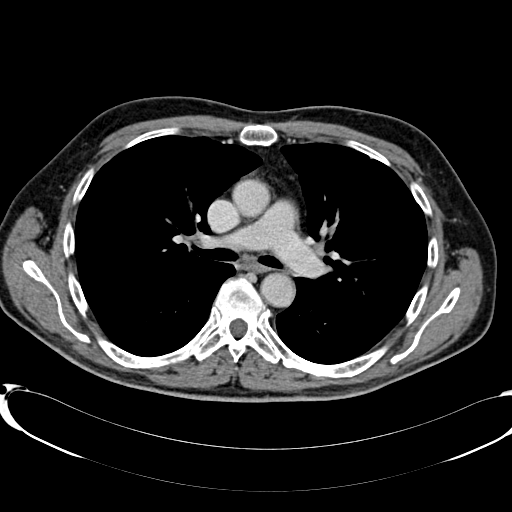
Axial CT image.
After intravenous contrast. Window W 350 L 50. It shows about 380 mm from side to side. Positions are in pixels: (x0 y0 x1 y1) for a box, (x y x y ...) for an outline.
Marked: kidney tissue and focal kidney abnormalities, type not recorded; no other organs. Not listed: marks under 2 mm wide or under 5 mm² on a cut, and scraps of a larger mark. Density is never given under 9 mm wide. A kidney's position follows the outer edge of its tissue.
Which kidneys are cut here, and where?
No kidney is on this slice, which lies about 21 cm above the level of the kidney.
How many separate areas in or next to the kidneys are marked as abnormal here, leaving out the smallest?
None.